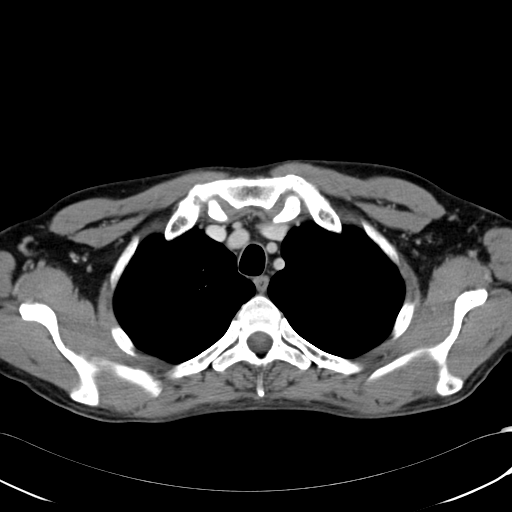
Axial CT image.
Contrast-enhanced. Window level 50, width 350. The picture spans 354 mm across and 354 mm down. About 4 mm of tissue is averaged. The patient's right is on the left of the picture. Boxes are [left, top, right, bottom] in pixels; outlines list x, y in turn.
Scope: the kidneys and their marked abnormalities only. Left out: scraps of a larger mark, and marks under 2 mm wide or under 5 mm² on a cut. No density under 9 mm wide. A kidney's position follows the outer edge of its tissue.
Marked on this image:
This slice is about 26 cm above the level of the kidneys and shows no kidney.